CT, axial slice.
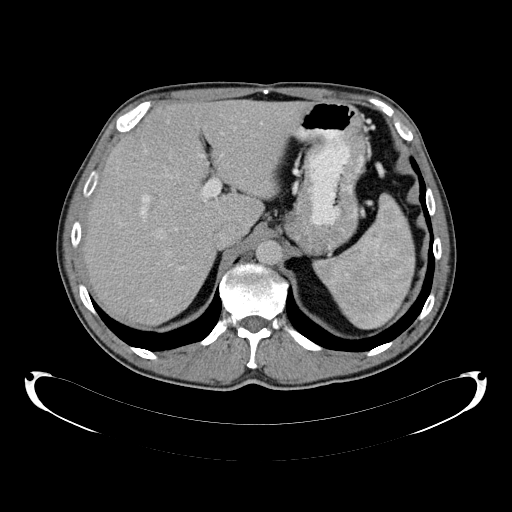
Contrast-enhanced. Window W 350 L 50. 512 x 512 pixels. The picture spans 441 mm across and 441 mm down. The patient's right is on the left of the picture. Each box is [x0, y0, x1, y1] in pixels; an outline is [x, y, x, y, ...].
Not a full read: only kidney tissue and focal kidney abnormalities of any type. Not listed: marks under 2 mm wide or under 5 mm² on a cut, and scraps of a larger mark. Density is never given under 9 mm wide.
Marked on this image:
No kidney is on this slice, which lies less than 3 cm above the level of the kidneys.